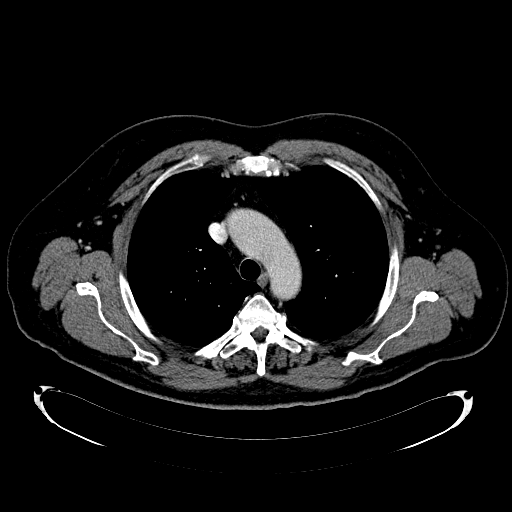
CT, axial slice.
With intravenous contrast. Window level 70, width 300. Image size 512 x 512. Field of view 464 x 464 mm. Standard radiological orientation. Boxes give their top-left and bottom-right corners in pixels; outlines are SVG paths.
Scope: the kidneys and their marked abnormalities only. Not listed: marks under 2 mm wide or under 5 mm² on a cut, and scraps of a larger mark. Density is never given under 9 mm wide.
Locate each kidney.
The slice lies above the level of the kidneys, by roughly 21 cm; no kidney tissue is cut.
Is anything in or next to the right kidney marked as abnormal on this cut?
No.
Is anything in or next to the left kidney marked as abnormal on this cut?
No.